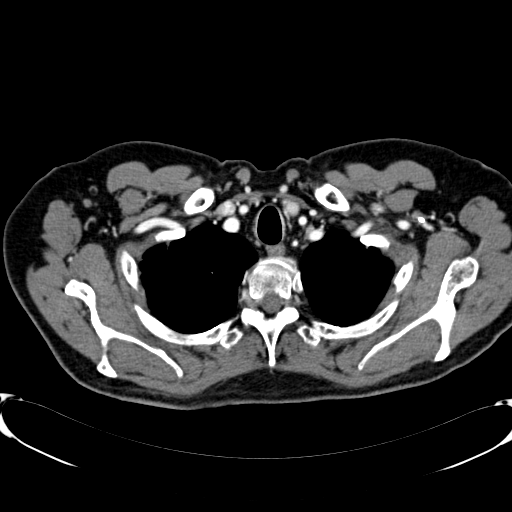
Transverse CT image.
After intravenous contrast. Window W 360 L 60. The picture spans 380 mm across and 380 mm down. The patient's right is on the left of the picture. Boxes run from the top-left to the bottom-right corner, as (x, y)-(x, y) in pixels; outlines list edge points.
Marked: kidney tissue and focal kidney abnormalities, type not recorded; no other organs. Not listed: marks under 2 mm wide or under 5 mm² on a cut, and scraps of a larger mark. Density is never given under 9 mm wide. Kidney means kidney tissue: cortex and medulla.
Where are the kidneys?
This slice is roughly 28 cm above the level of the kidneys and shows no kidney.
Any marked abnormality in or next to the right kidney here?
No.
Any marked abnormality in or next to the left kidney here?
No.